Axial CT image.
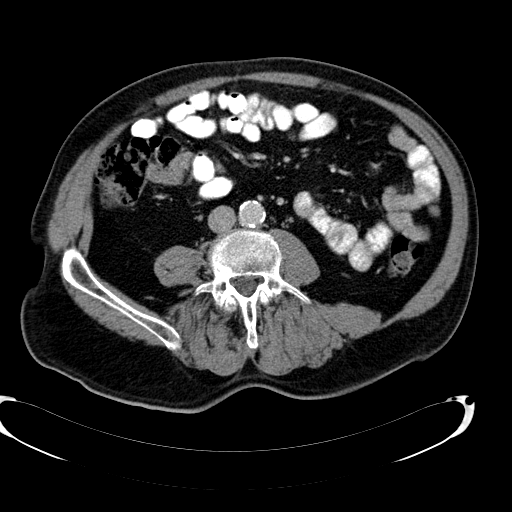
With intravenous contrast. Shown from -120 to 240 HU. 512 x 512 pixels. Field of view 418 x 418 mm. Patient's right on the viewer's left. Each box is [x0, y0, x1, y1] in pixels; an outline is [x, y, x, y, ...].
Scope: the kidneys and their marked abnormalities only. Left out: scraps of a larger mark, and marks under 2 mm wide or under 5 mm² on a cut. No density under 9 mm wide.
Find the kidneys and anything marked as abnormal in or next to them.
This slice is less than 3 cm below the level of the kidneys and shows no kidney.